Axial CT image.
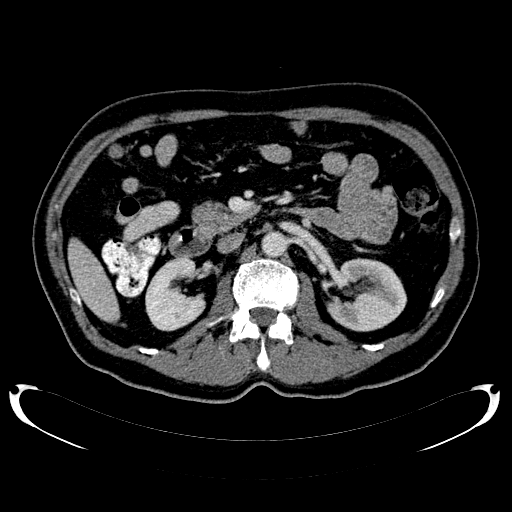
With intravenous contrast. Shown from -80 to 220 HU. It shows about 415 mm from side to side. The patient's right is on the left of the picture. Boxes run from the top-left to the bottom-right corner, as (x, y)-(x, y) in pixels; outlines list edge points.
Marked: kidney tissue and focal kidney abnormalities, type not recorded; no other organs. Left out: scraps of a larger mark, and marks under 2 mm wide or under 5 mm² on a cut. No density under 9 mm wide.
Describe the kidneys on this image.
Right kidney tissue: outline (175, 258) (188, 258) (195, 263) (195, 270) (186, 277) (177, 278) (177, 281) (171, 285) (171, 288) (176, 291) (184, 300) (203, 298) (204, 306) (200, 315) (193, 321) (173, 331) (163, 331) (157, 327) (150, 318) (145, 305) (145, 296) (148, 287) (155, 275) (166, 264) (175, 260), cut through its mid portion. Left kidney tissue: outline (353, 259) (378, 260) (379, 262) (384, 263) (394, 270) (397, 277) (401, 281) (403, 289) (405, 290) (406, 294) (406, 306) (403, 309) (401, 315) (395, 321) (387, 324) (385, 327) (368, 332) (353, 331) (352, 329) (344, 327) (336, 321) (334, 321) (332, 317) (329, 315) (326, 306) (326, 300) (341, 301) (344, 303) (352, 303) (368, 287) (373, 285) (373, 284) (367, 279) (362, 279) (357, 282) (347, 282) (344, 279) (341, 273) (341, 266) (348, 260), at the level of its mid portion.
Focal abnormality of the right kidney, at (173, 313)-(180, 320); smaller than 5 mm in this plane.
The left kidney shows no marked focal abnormality here.